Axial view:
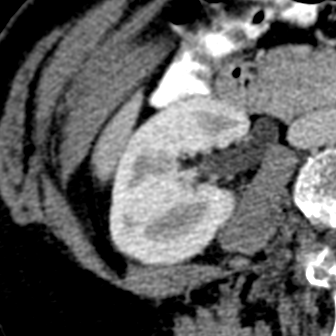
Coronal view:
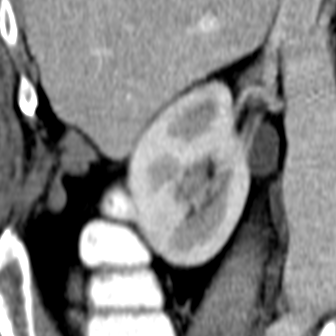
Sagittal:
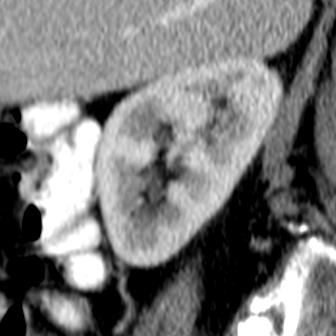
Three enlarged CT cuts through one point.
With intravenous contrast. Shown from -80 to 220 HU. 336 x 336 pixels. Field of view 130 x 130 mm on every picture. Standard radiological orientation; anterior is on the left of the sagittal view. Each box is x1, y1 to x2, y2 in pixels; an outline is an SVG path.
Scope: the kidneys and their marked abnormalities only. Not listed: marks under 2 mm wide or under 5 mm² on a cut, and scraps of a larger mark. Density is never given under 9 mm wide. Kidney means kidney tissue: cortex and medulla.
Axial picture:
Right kidney tissue: outline M184 100H219L221 102L231 104L237 108L246 119H249V132L244 135H240L235 142L231 144L223 143L220 146H193L180 157L183 160V167L180 170L185 177L183 179L185 183L188 185L194 182L198 189H209L213 185H218L231 195V212L224 225L201 248L179 260L153 262L151 260L139 258L129 254L122 247L112 241V237L110 235V208L114 204L116 177L127 155V151L131 147V143L135 135L145 125V123L160 110L170 108L174 104H180Z, cut through its mid portion.
The right kidney shows no marked abnormality here.
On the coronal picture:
Right kidney tissue: outline M208 84H220L227 88L233 119V132L234 135L243 142L238 148L246 160V174L249 181V187L243 209L220 249L213 257L200 266L195 268H183L173 264L170 259L153 249L149 241L135 206V198L132 189L133 177L131 172V161L133 154L139 147L146 132L154 127L155 120L170 109L183 96Z.
No abnormality is recorded in the right kidney on this cut.
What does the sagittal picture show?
Right kidney tissue: outline M220 60H252L266 68L271 73L275 74L281 84V102L276 110L271 125L262 135L253 154L243 169L239 182L223 200L214 215L179 249L162 262L158 268L153 270L135 269L120 257L113 249L98 191L97 163L107 121L129 96L163 77L172 76L181 73L188 68Z.
No focal abnormality is marked in the right kidney on this image.